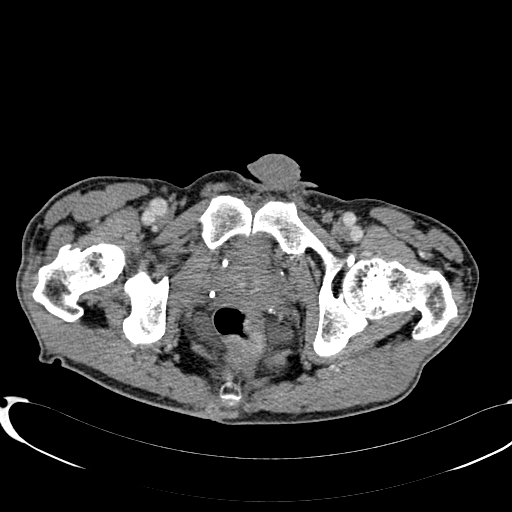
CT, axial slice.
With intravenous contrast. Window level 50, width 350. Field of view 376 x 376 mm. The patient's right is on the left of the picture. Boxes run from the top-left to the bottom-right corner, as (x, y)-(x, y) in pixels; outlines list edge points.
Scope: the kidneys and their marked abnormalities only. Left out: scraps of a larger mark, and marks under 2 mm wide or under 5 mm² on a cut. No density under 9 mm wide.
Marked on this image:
This slice is roughly 21 cm below the level of the kidneys and shows no kidney.